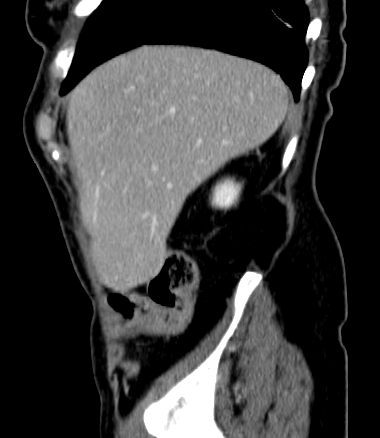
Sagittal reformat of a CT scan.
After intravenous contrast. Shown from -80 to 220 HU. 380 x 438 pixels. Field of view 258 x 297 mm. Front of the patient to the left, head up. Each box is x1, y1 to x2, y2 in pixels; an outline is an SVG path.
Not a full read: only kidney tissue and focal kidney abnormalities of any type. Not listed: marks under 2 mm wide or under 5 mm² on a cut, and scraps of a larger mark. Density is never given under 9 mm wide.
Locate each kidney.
Right kidney tissue: outline M226 179L234 182H237L240 185L239 198L236 203L229 208H216L211 203L212 191L217 185L218 182H222Z.
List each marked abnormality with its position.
No focal abnormality is recorded in the right kidney on this cut.